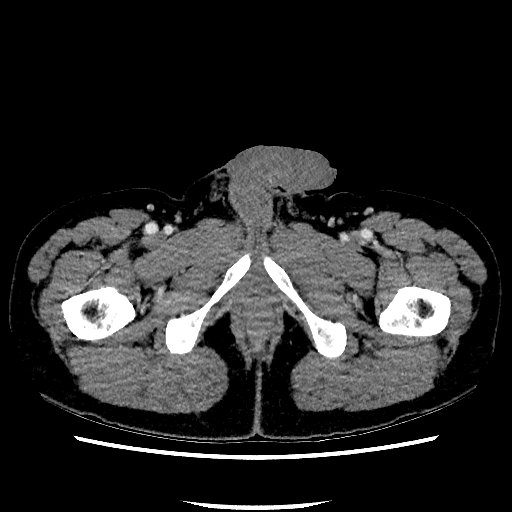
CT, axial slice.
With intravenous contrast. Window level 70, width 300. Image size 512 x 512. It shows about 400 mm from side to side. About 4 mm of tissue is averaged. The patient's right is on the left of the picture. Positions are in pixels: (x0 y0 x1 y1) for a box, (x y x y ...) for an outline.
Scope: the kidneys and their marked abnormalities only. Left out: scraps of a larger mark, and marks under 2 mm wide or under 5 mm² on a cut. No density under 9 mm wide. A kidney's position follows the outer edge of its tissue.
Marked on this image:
The slice lies below the level of the kidneys, by about 24 cm; no kidney tissue is cut.